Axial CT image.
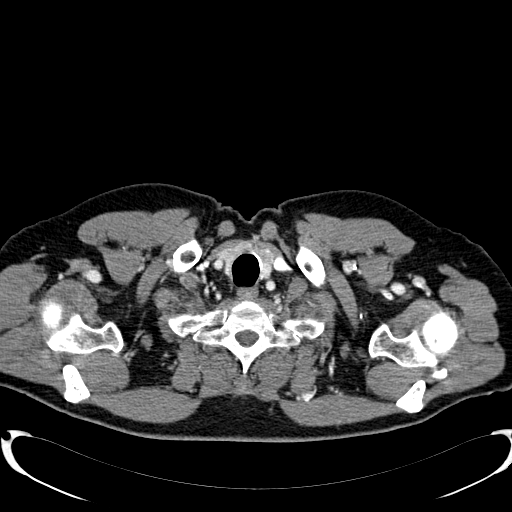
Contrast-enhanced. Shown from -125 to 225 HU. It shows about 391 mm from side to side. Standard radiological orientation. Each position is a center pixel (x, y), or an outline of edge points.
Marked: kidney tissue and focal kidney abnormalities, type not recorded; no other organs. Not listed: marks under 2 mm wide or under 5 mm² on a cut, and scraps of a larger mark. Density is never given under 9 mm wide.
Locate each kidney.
This slice is roughly 31 cm above the level of the kidney and shows no kidney.
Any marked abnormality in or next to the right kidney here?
No.
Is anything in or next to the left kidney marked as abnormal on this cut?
No.